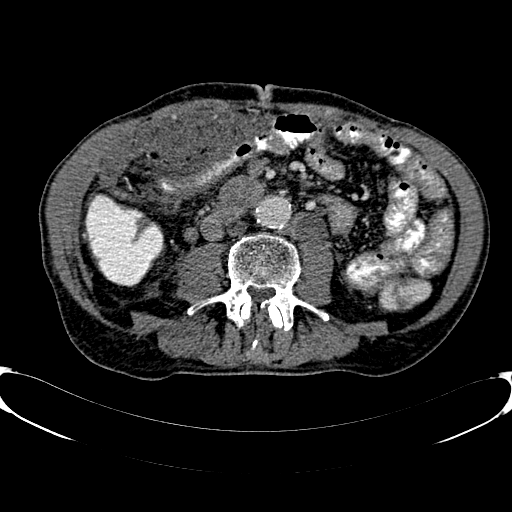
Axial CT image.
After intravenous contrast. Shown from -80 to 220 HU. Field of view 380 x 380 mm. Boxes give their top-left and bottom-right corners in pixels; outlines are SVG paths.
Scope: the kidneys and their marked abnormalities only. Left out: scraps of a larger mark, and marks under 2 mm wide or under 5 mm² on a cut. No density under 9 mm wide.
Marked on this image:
The slice lies below the level of the kidneys, by less than 3 cm; no kidney tissue is cut.